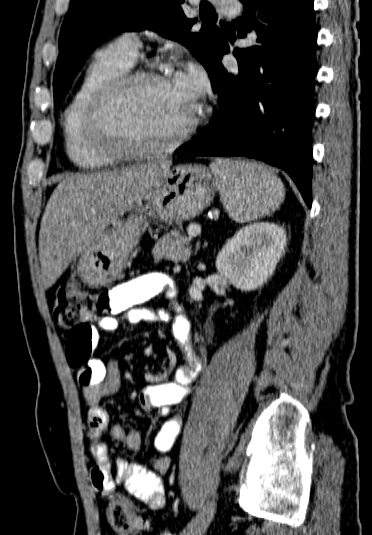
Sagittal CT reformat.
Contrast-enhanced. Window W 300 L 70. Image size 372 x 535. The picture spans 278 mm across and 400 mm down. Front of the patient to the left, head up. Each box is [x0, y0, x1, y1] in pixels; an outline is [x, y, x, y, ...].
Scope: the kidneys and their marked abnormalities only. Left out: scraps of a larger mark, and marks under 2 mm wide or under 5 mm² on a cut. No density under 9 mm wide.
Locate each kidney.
Left kidney tissue: outline [263, 221, 272, 221, 284, 227, 286, 239, 284, 254, 280, 258, 272, 275, 257, 289, 253, 289, 251, 291, 242, 291, 230, 281, 225, 279, 222, 276, 222, 274, 217, 271, 215, 266, 217, 257, 227, 241, 232, 235, 235, 235, 237, 231, 251, 223, 260, 223].
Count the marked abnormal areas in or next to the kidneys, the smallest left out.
None.
No focal abnormality is marked in the left kidney on this image.